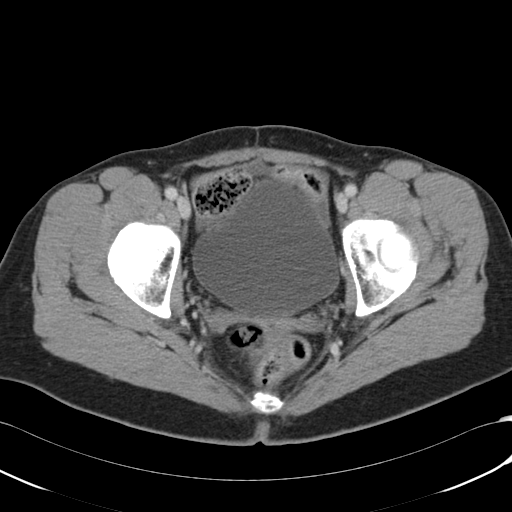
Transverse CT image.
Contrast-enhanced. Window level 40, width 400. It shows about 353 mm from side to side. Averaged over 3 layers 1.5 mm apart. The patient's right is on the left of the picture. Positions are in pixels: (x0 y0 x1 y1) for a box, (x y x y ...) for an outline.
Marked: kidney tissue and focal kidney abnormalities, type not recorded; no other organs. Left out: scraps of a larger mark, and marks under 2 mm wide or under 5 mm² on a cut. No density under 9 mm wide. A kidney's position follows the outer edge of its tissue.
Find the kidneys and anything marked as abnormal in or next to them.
This slice is about 15 cm below the level of the kidneys and shows no kidney.